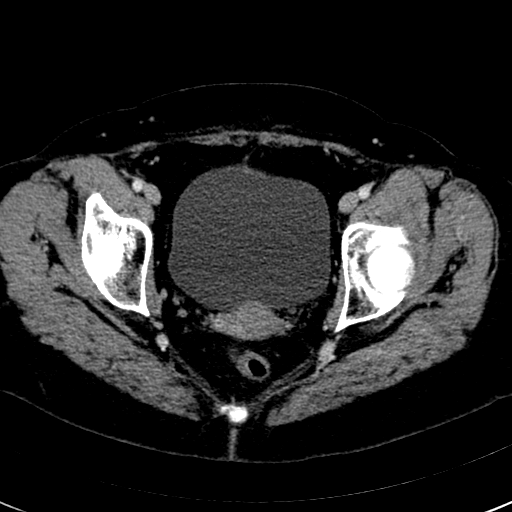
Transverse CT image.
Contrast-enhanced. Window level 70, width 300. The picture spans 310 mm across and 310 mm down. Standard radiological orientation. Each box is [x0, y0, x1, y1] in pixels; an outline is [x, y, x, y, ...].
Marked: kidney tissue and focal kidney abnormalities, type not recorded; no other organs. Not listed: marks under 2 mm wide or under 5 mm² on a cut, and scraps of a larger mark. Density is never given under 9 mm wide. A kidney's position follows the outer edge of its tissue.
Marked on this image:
This slice is roughly 18 cm below the level of the kidneys and shows no kidney.